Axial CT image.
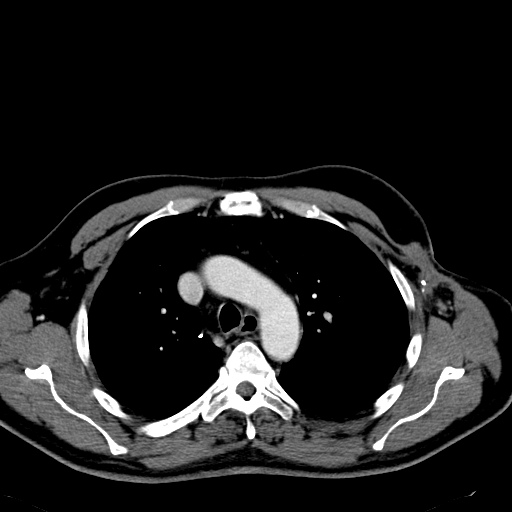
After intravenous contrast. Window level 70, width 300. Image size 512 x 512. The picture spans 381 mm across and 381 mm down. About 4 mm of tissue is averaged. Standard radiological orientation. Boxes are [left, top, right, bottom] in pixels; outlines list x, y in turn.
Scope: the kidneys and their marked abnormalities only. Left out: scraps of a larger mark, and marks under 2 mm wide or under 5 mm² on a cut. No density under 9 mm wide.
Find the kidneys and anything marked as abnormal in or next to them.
This slice is about 19 cm above the level of the kidneys and shows no kidney.